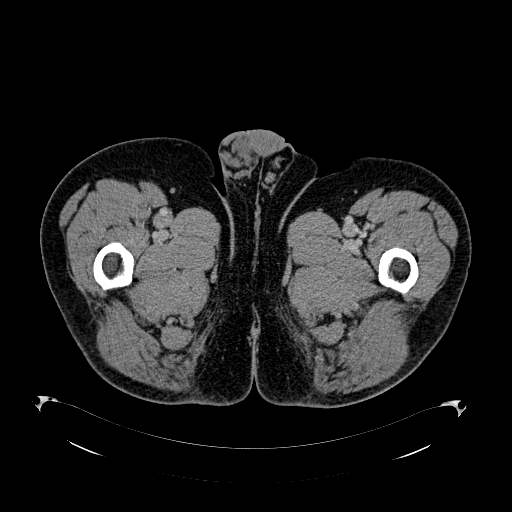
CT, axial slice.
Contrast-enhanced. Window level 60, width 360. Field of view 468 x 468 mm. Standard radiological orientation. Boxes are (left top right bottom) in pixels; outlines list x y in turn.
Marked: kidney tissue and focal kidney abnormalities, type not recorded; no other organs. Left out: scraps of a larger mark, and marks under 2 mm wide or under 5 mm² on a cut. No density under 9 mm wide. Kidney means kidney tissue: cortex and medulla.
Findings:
No kidney is on this slice, which lies about 31 cm below the level of the kidneys.